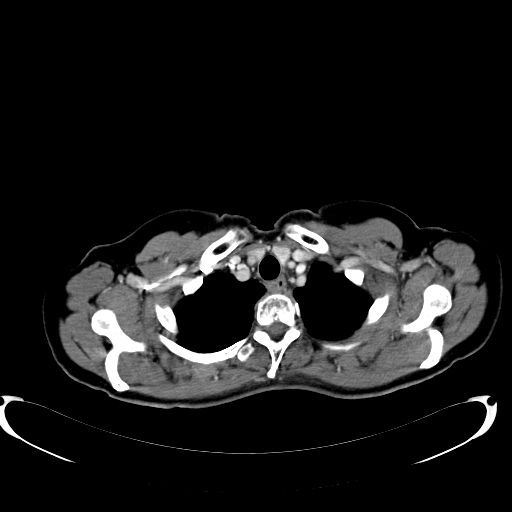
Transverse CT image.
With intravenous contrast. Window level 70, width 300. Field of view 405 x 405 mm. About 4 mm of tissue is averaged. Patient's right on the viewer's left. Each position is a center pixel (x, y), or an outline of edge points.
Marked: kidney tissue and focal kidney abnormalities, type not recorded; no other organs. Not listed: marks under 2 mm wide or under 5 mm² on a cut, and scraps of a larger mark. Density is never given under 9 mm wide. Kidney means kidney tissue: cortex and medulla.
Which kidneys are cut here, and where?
The slice lies above the level of the kidney, by roughly 24 cm; no kidney tissue is cut.
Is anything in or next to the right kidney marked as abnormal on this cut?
No.
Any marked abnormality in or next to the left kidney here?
No.